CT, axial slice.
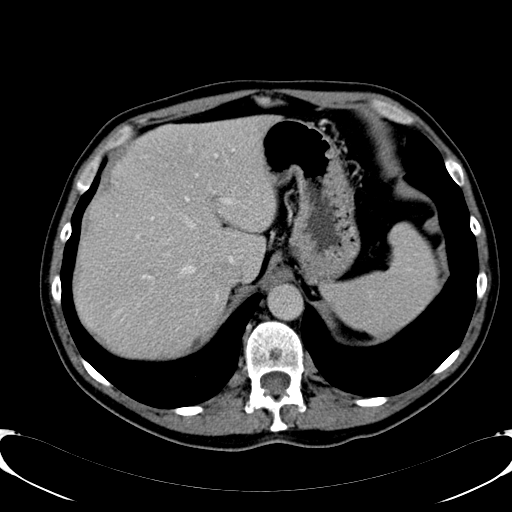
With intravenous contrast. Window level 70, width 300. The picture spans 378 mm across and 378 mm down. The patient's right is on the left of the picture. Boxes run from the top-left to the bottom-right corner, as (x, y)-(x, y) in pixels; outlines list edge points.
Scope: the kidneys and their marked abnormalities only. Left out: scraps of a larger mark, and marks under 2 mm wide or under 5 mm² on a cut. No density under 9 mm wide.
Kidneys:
No kidney is on this slice, which lies about 3 cm above the level of the kidney.